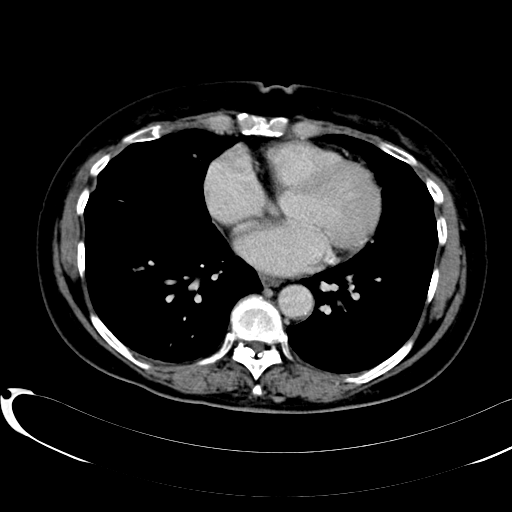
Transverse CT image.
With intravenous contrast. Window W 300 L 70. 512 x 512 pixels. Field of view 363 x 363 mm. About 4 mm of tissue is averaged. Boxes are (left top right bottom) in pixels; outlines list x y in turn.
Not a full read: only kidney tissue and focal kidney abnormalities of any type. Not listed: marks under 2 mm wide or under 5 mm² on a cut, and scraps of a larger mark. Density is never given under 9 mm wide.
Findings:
The slice lies above the level of the kidneys, by about 9 cm; no kidney tissue is cut.